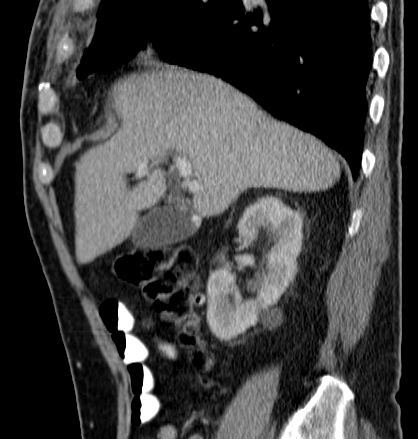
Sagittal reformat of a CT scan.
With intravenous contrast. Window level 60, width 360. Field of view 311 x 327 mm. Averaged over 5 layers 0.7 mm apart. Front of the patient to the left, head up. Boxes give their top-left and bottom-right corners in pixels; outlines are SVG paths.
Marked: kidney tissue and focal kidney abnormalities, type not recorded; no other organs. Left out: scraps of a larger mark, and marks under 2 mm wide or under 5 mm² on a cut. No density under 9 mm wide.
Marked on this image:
Right kidney tissue: outline M265 196H275L281 198L283 202L295 211L300 212L303 225V247L297 259L295 280L276 305L272 308H269L259 316L260 322L239 334L235 338L223 341L217 338L207 324L208 279L210 273L214 270L224 266L231 267L235 278V286L234 296L229 300V301L234 307L240 300L254 298L259 293V285L266 271V267L269 260V250L275 244L274 233L270 228H261L258 232L257 238H240L239 224L243 212L246 208L250 204Z.
The right kidney has an abnormality of 18 by 17 mm, posterior lower pole, at x1=258 y1=307 x2=285 y2=331; average density 20 HU, near water density, darker than the nearby kidney tissue (about 100 HU).